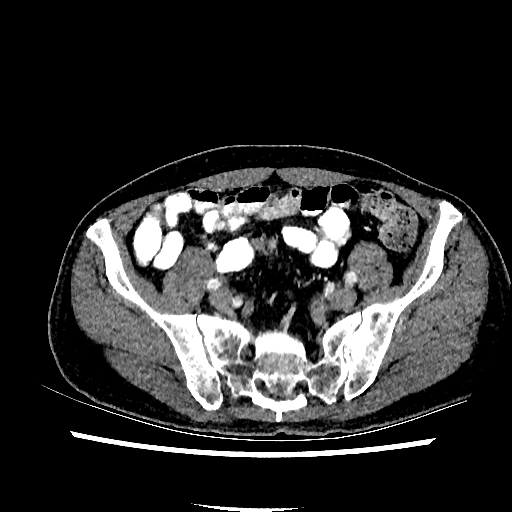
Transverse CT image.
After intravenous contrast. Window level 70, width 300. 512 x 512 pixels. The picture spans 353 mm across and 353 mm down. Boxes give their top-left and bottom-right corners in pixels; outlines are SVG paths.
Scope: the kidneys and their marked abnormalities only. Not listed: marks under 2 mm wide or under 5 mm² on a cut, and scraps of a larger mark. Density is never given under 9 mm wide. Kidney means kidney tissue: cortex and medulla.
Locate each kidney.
No kidney is on this slice, which lies about 10 cm below the level of the kidneys.
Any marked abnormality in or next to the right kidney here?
No.
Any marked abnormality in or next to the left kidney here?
No.